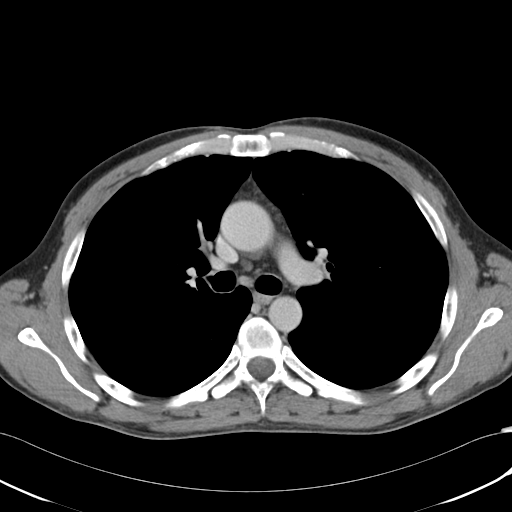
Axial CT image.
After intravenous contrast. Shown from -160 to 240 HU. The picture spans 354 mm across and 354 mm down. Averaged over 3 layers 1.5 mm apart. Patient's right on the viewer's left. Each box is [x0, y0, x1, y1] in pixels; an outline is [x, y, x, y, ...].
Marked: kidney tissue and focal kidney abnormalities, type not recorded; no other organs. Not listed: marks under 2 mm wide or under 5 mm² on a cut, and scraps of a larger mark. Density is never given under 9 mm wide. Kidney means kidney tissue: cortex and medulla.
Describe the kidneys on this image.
No kidney is on this slice, which lies about 19 cm above the level of the kidneys.